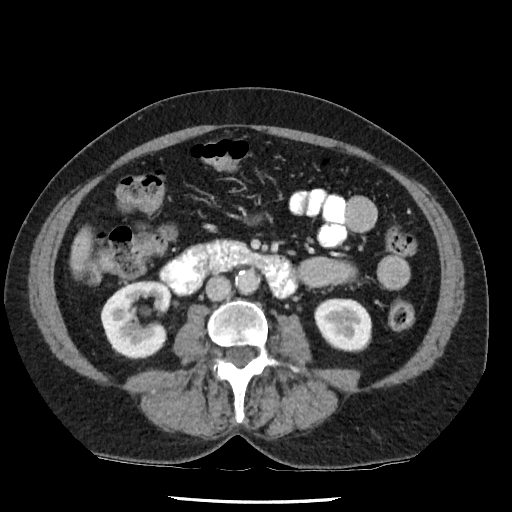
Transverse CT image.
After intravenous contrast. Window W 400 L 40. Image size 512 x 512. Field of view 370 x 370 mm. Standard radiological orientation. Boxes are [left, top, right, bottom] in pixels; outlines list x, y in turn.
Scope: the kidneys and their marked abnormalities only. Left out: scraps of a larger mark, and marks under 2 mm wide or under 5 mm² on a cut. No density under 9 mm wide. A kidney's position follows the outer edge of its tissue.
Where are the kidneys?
Right kidney [99, 280, 172, 360]. Left kidney [314, 297, 373, 353], at the level of its lower third.
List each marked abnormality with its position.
No focal abnormality is marked in either kidney on this image.